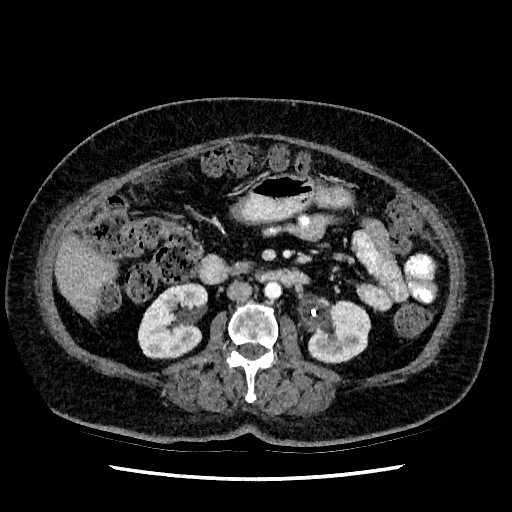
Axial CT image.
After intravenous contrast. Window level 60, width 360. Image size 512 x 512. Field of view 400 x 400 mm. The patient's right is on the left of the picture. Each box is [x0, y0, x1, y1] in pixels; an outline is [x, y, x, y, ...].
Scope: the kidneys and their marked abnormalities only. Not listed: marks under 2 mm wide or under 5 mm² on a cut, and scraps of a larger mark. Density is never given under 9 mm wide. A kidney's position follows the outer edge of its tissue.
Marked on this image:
Right kidney tissue: outline [184, 284, 201, 285, 205, 289, 207, 294, 206, 303, 204, 306, 188, 307, 179, 305, 176, 307, 172, 312, 174, 320, 170, 324, 169, 328, 172, 330, 182, 325, 195, 326, 197, 329, 200, 330, 201, 333, 200, 342, 186, 355, 179, 357, 152, 358, 146, 356, 143, 353, 141, 345, 139, 344, 138, 340, 138, 330, 141, 325, 143, 315, 145, 314, 147, 308, 161, 294, 167, 291, 169, 288], cut through its interpolar region. Left kidney tissue: outline [339, 301, 348, 301, 355, 303, 356, 305, 364, 308, 366, 313, 369, 315, 371, 328, 369, 332, 369, 340, 367, 341, 367, 347, 360, 355, 348, 361, 324, 362, 317, 360, 308, 351, 308, 340, 316, 330, 323, 330, 328, 335, 329, 338, 333, 338, 335, 336, 334, 305]; the slice crosses its interpolar region.
No focal abnormality is marked in either kidney on this image.